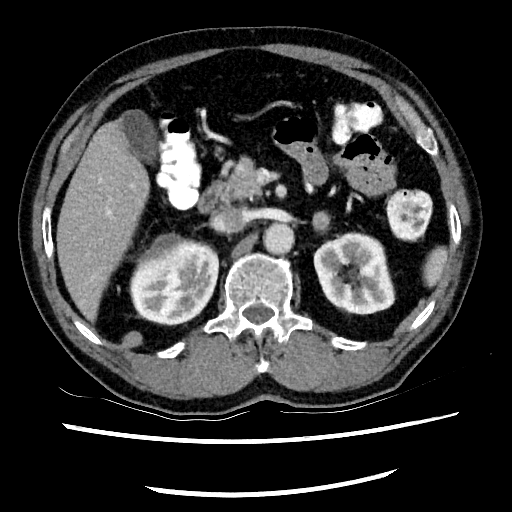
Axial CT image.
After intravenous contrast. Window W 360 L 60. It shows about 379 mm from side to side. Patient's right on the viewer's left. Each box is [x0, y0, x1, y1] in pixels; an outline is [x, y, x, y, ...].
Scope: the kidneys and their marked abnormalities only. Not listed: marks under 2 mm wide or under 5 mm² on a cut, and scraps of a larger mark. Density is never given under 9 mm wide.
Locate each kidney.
Right kidney tissue: outline [188, 243, 195, 243, 204, 246, 212, 251, 215, 256, 217, 254, 219, 269, 216, 284, 211, 297, 198, 315, 183, 323, 169, 325, 160, 324, 158, 322, 146, 319, 138, 313, 131, 294, 131, 283, 135, 273, 153, 258]. Left kidney tissue: [312, 232, 396, 317], cut through its upper third.
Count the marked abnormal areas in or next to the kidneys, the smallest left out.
One.
36 x 13 mm mass next to the right kidney, outline [164, 234, 172, 234, 178, 236, 180, 237, 182, 243, 175, 246, 161, 255, 150, 259, 140, 266, 141, 260, 145, 256, 145, 254, 151, 249, 154, 244, 156, 237]; probably arising from the adrenal gland; about 35 HU inside, lower than the kidney tissue beside it (about 160 HU).
No focal abnormality is marked in the left kidney on this image.